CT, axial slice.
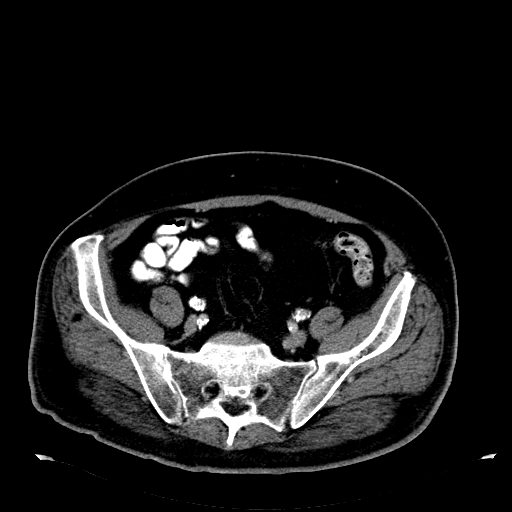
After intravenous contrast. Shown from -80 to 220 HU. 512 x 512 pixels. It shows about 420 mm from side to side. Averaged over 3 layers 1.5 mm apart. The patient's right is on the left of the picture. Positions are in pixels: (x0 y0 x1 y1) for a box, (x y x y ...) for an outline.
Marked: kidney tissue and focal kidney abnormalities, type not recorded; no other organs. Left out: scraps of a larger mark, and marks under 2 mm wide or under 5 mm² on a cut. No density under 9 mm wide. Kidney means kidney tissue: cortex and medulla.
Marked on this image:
The slice lies below the level of the kidneys, by about 11 cm; no kidney tissue is cut.